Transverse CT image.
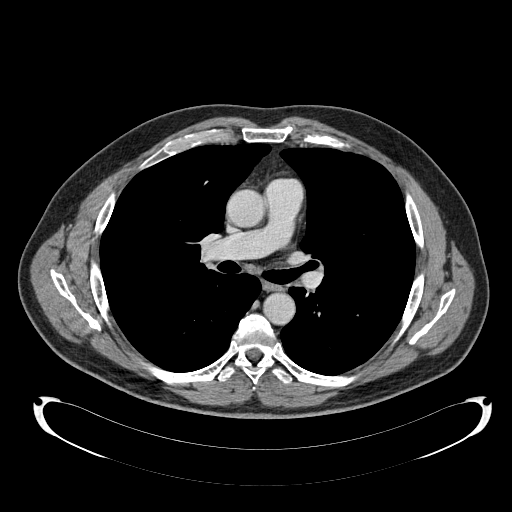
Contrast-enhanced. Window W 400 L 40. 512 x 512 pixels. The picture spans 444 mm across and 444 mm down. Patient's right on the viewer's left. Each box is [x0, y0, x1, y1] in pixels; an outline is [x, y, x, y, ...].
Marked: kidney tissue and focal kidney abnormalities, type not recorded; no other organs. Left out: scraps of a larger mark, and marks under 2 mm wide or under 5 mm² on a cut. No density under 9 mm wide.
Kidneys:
The slice lies above the level of the kidneys, by roughly 17 cm; no kidney tissue is cut.